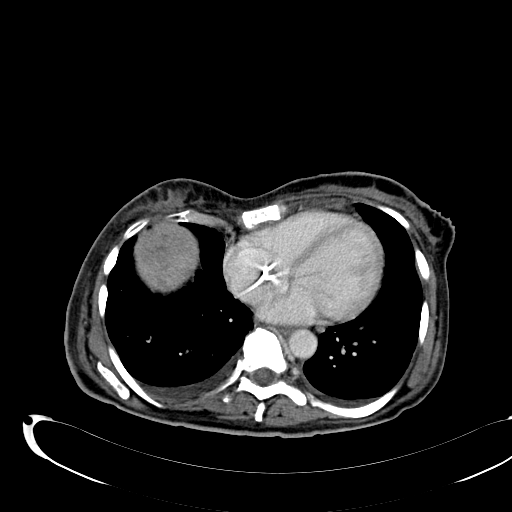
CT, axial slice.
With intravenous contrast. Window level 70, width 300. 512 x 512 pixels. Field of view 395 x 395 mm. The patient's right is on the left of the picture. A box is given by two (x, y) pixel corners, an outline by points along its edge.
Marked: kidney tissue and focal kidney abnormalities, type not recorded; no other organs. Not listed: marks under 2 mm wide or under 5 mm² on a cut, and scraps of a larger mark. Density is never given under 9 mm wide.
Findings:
No kidney is on this slice, which lies roughly 7 cm above the level of the kidneys.